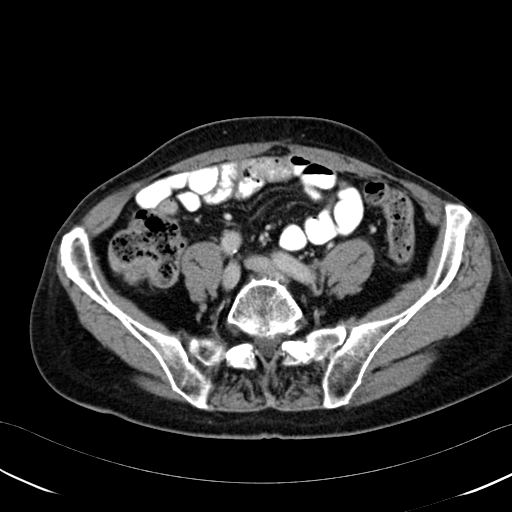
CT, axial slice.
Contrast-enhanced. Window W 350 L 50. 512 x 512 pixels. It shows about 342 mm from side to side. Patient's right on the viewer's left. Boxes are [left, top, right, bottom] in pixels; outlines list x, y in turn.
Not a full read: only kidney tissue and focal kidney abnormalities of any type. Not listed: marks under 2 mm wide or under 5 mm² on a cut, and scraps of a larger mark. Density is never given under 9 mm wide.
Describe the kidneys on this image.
No kidney is on this slice, which lies roughly 4 cm below the level of the kidneys.